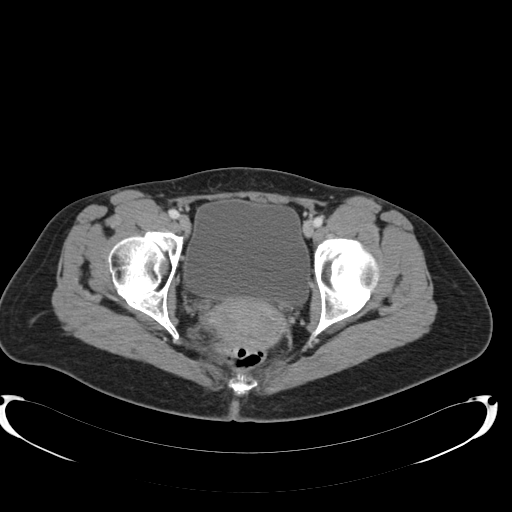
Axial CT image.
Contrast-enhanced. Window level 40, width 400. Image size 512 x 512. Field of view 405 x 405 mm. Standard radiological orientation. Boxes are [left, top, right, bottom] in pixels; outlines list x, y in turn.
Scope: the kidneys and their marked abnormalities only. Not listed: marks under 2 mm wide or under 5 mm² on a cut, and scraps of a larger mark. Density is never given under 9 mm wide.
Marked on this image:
This slice is about 16 cm below the level of the kidney and shows no kidney.